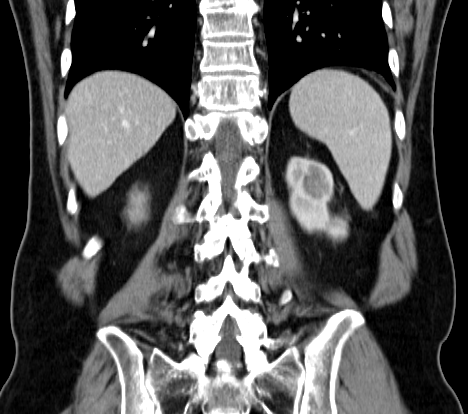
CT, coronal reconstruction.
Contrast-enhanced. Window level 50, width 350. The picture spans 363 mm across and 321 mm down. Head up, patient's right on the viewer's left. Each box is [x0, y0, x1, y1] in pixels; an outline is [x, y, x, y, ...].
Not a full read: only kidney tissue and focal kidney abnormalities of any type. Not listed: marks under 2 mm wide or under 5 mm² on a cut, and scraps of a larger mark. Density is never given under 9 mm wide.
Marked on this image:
Right kidney [127, 191, 146, 223]. Left kidney tissue: [284, 154, 350, 240].
No lesion is recorded in either kidney on this cut.